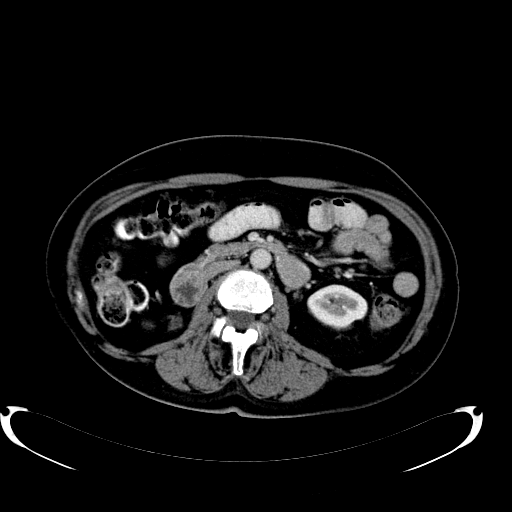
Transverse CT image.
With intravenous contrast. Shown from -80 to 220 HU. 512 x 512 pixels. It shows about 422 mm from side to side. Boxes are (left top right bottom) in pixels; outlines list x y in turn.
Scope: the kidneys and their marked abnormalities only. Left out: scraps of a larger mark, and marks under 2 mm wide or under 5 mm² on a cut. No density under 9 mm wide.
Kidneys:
This cut lies at the very end of the right kidney. Left kidney (305 283 370 331); the slice crosses its lower pole.
No focal abnormality is marked in the left kidney on this image.